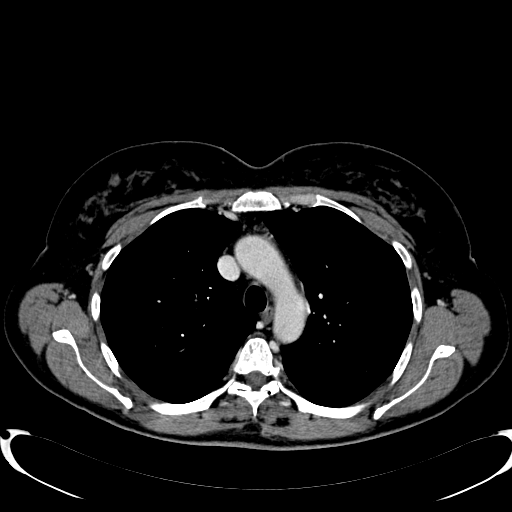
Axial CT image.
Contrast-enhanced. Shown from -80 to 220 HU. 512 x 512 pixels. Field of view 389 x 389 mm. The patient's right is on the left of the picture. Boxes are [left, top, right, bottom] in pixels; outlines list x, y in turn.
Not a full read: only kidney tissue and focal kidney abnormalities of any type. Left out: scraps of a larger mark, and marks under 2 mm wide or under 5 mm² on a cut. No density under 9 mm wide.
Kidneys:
This slice is about 17 cm above the level of the kidneys and shows no kidney.